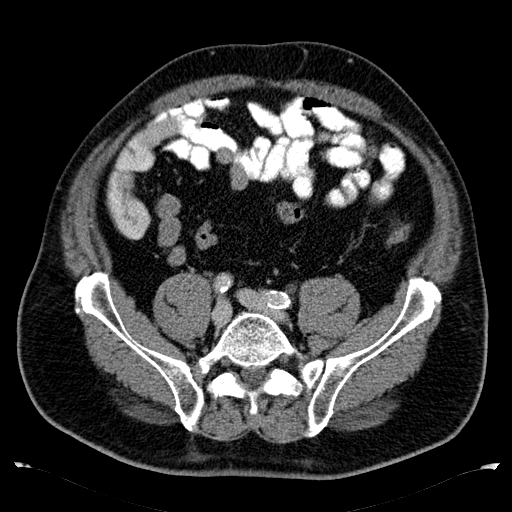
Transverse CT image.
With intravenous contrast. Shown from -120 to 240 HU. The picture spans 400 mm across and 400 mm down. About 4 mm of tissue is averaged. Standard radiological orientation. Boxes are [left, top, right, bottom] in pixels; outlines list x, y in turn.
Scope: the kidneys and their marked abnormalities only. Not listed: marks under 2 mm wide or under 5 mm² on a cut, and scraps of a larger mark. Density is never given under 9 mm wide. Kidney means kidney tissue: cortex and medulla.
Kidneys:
No kidney is on this slice, which lies roughly 6 cm below the level of the kidneys.